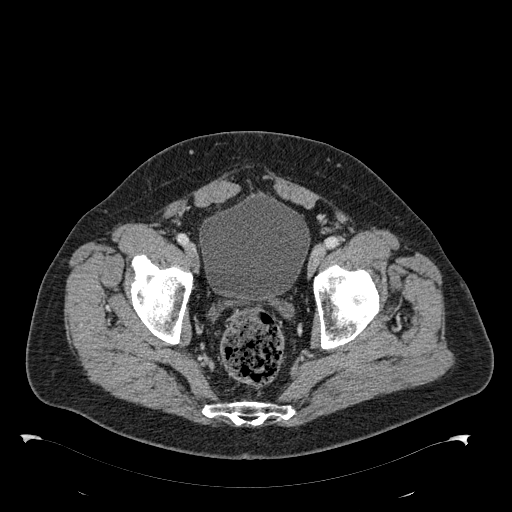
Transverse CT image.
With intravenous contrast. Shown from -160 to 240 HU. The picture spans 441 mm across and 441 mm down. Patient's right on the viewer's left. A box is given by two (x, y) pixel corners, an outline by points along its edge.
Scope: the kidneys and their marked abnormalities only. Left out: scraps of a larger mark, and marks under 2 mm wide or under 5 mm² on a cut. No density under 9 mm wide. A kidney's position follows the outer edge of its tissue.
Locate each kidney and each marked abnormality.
This slice is roughly 15 cm below the level of the kidneys and shows no kidney.